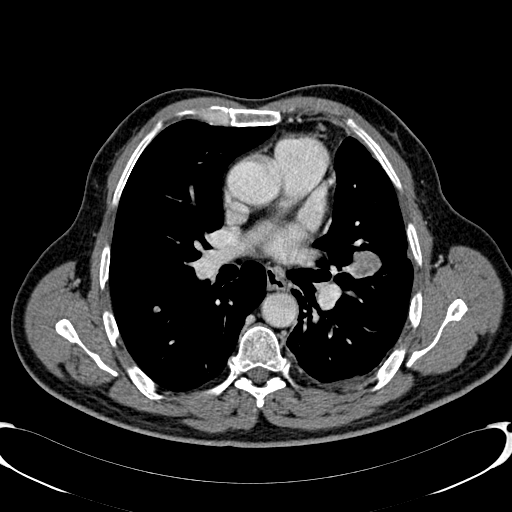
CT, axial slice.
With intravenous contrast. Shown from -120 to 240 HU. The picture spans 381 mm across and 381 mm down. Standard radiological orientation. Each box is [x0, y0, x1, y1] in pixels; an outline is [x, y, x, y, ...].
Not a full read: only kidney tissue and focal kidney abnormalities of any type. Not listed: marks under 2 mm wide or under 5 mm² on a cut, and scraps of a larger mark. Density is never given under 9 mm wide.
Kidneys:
The slice lies above the level of the kidneys, by roughly 15 cm; no kidney tissue is cut.